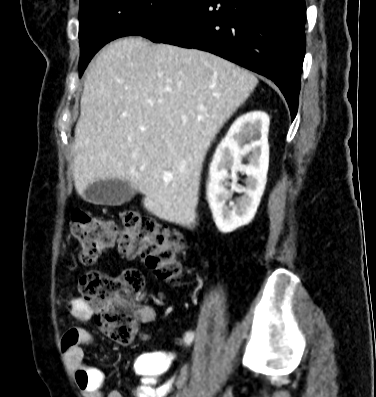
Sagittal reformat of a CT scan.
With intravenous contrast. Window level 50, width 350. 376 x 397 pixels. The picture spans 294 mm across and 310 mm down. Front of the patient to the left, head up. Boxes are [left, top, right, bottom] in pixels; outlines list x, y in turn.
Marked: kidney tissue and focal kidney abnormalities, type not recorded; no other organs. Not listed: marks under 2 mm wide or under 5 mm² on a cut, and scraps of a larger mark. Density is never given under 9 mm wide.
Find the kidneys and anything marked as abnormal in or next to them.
Right kidney tissue: [206, 108, 272, 235].
- 7 by 6 mm lesion of the right kidney, posterior part, at [251, 132, 262, 141].